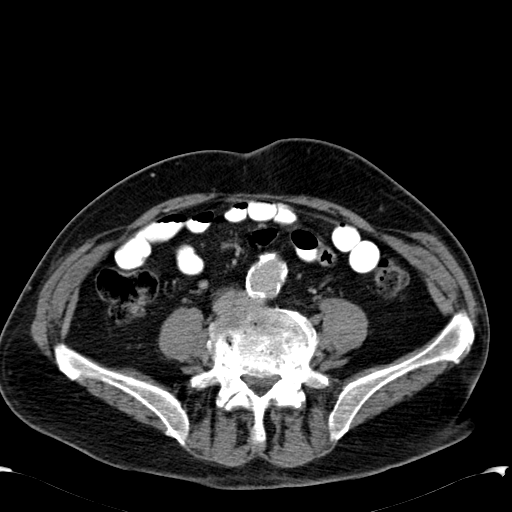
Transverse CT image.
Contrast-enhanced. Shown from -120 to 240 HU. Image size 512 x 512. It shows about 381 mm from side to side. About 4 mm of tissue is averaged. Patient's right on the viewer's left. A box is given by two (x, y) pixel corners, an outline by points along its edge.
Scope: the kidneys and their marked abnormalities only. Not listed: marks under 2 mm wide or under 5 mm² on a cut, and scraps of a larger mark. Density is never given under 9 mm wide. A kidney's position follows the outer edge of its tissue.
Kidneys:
The slice lies below the level of the kidneys, by roughly 4 cm; no kidney tissue is cut.